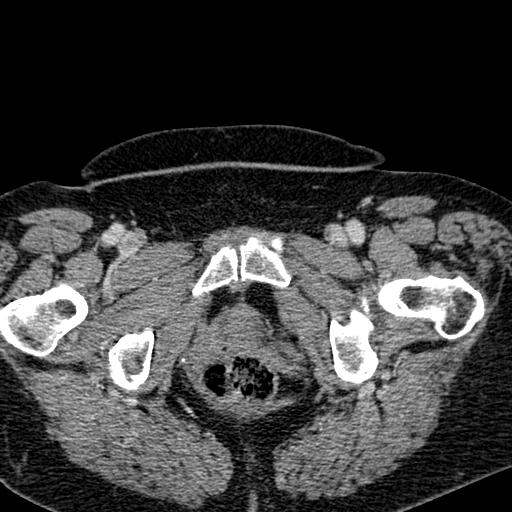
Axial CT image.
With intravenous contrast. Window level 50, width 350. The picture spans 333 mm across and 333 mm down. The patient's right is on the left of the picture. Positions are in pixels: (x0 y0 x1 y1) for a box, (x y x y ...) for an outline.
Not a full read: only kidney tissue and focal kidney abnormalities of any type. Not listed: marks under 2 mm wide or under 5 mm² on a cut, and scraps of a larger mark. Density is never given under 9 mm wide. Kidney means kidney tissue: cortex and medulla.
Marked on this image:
No kidney is on this slice, which lies about 18 cm below the level of the kidneys.